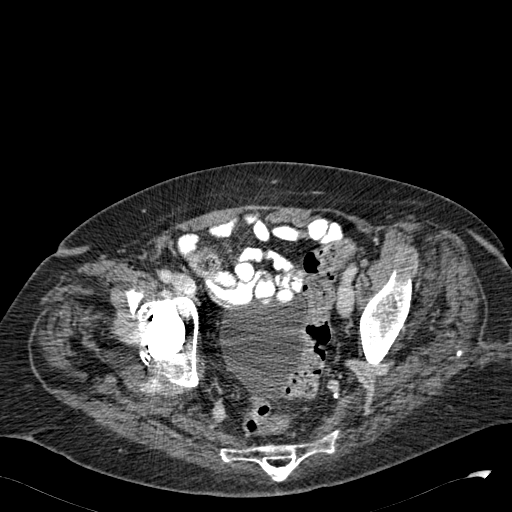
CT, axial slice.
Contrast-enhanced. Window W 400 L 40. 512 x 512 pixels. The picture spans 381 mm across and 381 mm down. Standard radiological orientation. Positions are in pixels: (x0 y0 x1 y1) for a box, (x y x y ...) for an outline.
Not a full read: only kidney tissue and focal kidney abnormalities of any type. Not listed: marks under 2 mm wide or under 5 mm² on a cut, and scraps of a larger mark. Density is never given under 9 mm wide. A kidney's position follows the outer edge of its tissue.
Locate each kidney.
The slice lies below the level of the kidneys, by roughly 11 cm; no kidney tissue is cut.
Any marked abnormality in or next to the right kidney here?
No.
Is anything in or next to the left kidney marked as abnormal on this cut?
No.